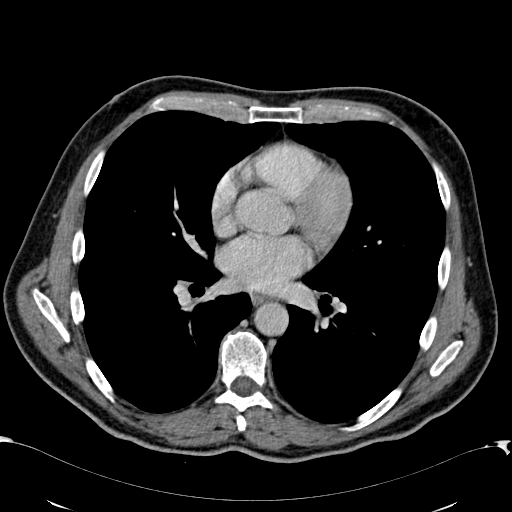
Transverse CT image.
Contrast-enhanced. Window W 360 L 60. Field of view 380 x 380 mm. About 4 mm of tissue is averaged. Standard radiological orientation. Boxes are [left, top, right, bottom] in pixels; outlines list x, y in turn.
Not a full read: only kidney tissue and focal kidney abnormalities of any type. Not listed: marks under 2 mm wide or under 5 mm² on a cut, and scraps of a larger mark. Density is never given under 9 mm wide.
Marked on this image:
No kidney is on this slice, which lies roughly 10 cm above the level of the kidneys.